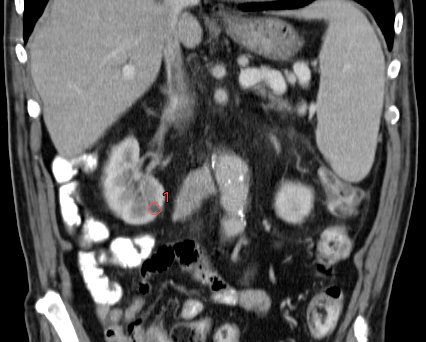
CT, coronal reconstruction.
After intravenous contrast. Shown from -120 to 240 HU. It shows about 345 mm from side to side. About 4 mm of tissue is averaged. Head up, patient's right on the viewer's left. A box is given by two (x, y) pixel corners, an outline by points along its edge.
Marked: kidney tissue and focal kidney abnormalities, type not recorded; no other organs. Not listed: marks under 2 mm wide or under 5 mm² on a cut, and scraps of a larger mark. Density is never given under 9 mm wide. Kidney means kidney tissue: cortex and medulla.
Right kidney tissue: (101, 135)-(167, 228). Left kidney (272, 179)-(316, 226).
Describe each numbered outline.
1. Focal abnormality of the right kidney, medial lower pole, 8 x 7 mm.